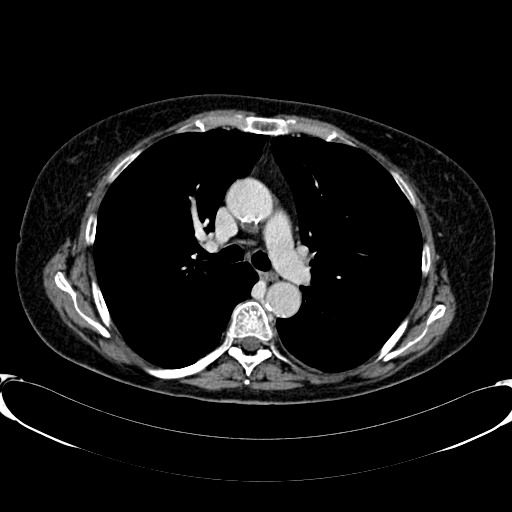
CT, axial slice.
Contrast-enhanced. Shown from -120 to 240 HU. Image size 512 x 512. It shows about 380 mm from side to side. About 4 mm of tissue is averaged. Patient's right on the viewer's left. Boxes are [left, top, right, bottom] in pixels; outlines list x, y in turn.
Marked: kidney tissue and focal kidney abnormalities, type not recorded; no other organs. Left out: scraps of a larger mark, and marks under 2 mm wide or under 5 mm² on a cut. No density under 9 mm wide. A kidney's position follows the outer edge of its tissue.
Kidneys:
The slice lies above the level of the kidney, by about 19 cm; no kidney tissue is cut.